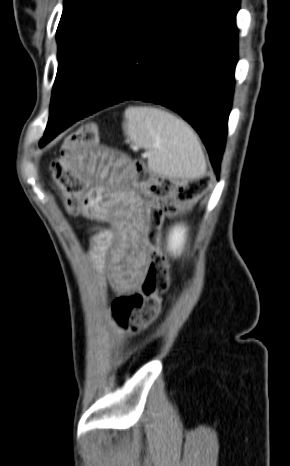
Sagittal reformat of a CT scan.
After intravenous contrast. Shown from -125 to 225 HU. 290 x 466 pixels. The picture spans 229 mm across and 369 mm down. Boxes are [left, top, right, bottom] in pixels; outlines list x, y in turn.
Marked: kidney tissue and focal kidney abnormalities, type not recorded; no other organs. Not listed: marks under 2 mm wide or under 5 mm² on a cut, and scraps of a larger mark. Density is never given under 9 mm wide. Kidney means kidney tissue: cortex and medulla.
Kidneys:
Left kidney tissue: outline [173, 228, 182, 228, 184, 235, 186, 237, 183, 246, 180, 248, 178, 252, 171, 252, 169, 247, 169, 238].